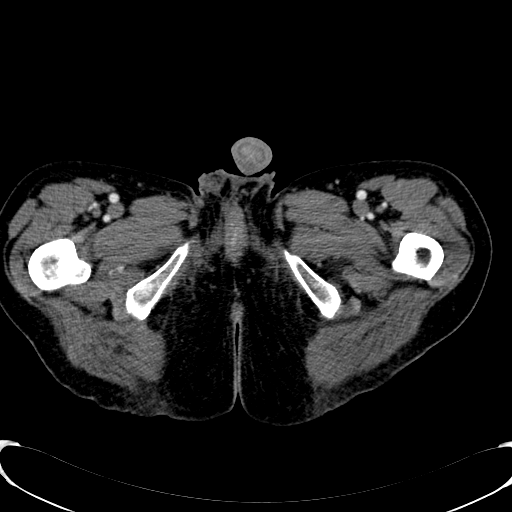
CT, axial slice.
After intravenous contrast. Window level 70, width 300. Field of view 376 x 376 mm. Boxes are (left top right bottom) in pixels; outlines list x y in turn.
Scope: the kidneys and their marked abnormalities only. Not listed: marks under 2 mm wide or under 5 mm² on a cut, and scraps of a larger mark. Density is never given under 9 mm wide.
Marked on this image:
No kidney is on this slice, which lies roughly 23 cm below the level of the kidneys.